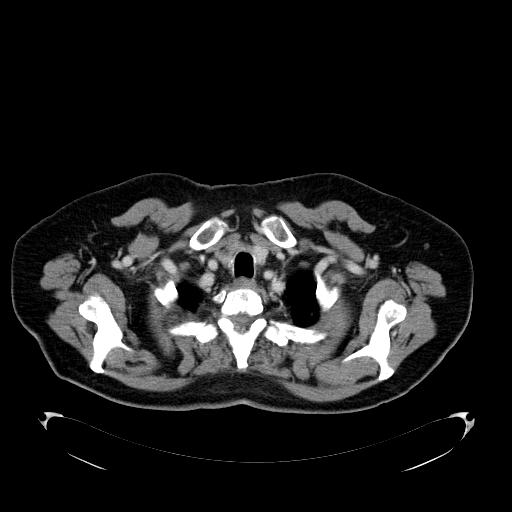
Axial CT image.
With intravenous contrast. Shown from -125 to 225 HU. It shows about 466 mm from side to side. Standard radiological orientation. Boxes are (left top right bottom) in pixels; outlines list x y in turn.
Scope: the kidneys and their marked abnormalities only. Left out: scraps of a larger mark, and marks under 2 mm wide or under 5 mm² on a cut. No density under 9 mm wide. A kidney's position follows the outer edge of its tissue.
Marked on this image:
The slice lies above the level of the kidneys, by roughly 29 cm; no kidney tissue is cut.